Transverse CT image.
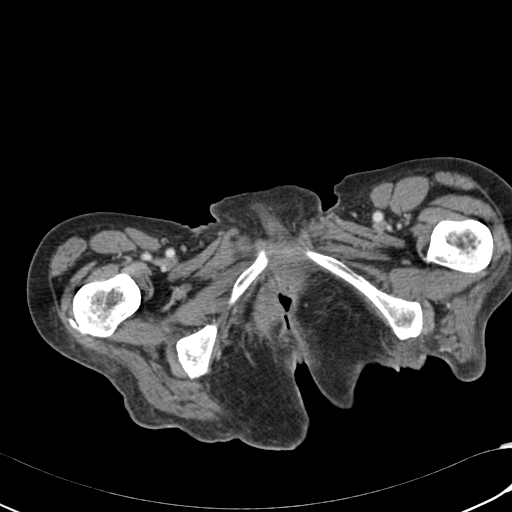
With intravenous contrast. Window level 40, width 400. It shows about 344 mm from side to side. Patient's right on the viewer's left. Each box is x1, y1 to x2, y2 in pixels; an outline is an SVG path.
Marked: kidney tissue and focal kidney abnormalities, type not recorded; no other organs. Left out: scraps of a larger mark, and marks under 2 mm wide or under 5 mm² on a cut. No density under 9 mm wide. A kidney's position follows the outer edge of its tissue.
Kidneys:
The slice lies below the level of the kidneys, by roughly 21 cm; no kidney tissue is cut.